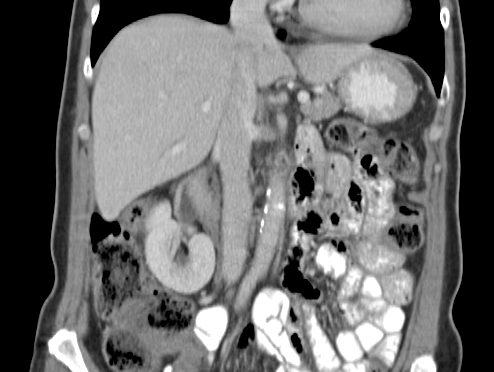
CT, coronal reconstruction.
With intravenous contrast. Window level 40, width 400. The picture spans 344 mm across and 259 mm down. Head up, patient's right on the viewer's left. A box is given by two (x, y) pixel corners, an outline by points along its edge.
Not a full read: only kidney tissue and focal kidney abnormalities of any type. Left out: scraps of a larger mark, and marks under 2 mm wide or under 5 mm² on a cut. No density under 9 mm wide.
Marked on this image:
Right kidney tissue: outline (161, 203) (167, 203) (169, 205) (171, 210) (171, 219) (174, 222) (176, 222) (177, 225) (182, 229) (183, 237) (176, 252) (176, 257) (179, 260) (183, 262) (189, 257) (190, 250) (188, 241) (194, 234) (209, 237) (212, 242) (215, 252) (214, 270) (207, 283) (197, 292) (180, 293) (172, 288) (165, 286) (153, 273) (148, 264) (148, 260) (145, 254) (146, 237) (148, 234) (148, 225) (146, 216) (154, 207). No left kidney on this image.
No focal abnormality is marked in the right kidney on this image.